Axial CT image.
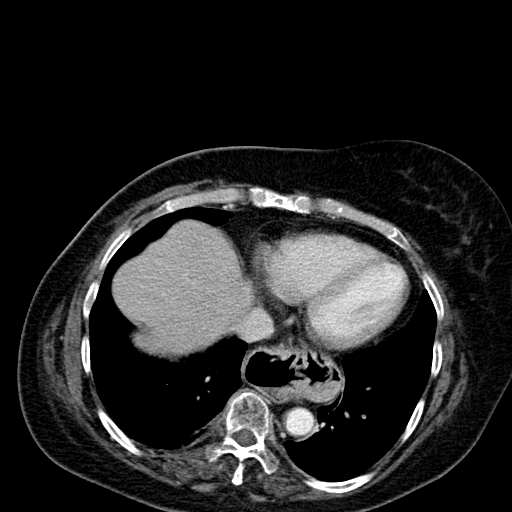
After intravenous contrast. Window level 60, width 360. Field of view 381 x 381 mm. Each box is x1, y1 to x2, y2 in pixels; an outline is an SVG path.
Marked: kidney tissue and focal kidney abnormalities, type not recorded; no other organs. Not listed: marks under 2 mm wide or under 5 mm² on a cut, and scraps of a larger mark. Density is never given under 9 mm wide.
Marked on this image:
The slice lies above the level of the kidneys, by about 5 cm; no kidney tissue is cut.